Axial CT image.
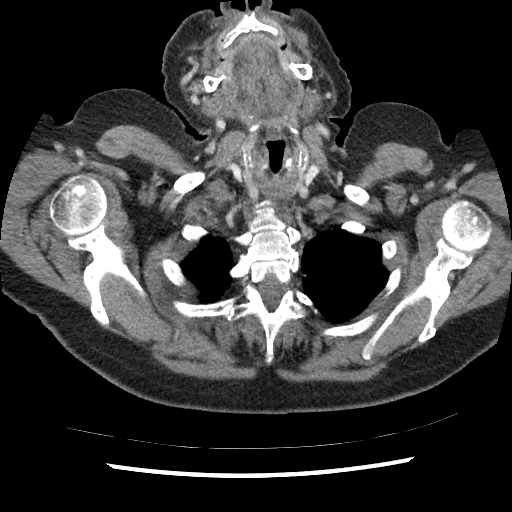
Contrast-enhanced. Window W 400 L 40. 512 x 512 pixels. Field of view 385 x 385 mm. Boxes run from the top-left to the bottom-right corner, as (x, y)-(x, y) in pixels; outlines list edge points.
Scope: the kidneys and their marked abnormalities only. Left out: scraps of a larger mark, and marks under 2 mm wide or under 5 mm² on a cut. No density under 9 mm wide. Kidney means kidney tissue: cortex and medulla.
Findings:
No kidney is on this slice, which lies roughly 19 cm above the level of the kidneys.